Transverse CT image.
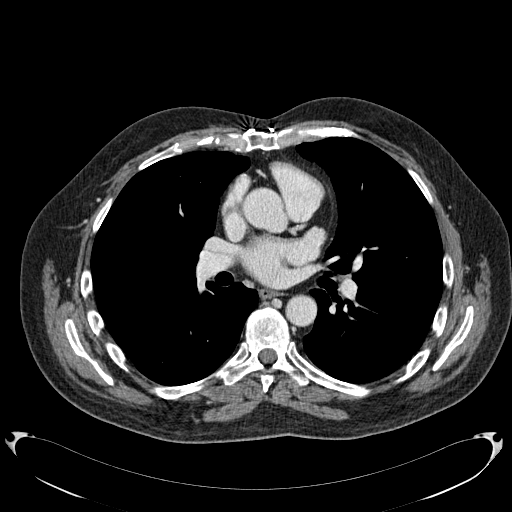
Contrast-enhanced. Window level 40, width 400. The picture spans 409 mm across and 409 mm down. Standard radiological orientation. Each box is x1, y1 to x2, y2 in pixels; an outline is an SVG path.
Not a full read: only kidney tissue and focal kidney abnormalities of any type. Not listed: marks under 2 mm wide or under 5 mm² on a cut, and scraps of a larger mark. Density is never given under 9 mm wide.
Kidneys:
This slice is about 12 cm above the level of the kidneys and shows no kidney.